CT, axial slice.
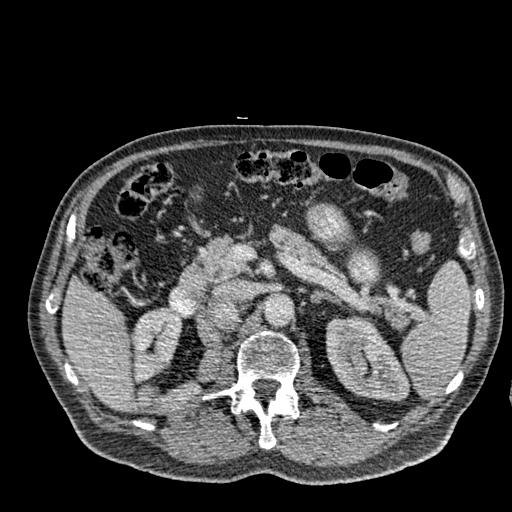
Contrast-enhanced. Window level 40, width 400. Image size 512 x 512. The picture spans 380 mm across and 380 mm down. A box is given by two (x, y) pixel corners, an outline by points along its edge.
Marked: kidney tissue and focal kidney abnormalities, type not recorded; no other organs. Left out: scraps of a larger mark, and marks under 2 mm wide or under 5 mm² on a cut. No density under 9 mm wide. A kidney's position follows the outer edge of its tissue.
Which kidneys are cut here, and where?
Right kidney tissue: outline (221, 298) (226, 298) (231, 300) (238, 307) (240, 322) (234, 329) (230, 331) (219, 329) (216, 327) (212, 321) (212, 311) (215, 306) (216, 301); the outlined structure lies near the midline and may not be kidney. Left kidney tissue: outline (353, 319) (363, 320) (372, 324) (389, 346) (409, 383) (407, 395) (403, 399) (398, 401) (390, 401) (386, 399) (357, 395) (351, 391) (336, 374) (335, 369) (328, 356) (327, 328) (329, 324) (334, 320); the slice crosses its upper third.
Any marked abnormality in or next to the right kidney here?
No. The right kidney shows no marked abnormality here.
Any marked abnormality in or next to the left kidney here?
No. The left kidney shows no marked abnormality here.